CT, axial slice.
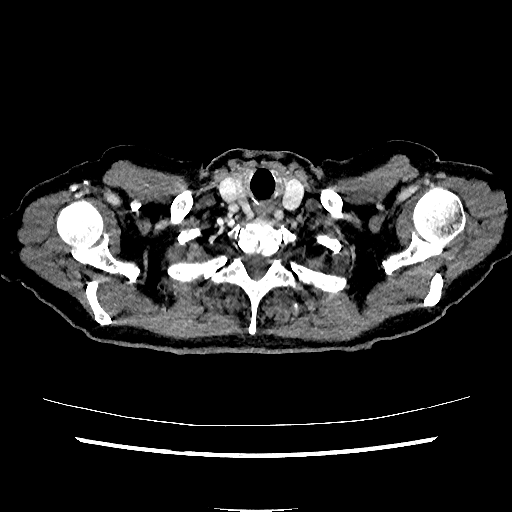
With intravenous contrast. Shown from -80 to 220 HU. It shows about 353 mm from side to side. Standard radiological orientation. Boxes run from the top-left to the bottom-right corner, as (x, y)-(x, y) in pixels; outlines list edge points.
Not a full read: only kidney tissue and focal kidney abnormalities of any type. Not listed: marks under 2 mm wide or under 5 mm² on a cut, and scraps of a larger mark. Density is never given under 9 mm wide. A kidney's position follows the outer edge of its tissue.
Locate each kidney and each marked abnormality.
This slice is roughly 24 cm above the level of the kidneys and shows no kidney.